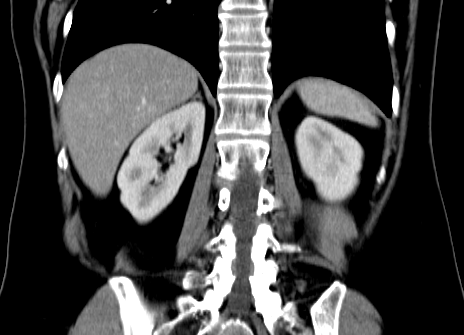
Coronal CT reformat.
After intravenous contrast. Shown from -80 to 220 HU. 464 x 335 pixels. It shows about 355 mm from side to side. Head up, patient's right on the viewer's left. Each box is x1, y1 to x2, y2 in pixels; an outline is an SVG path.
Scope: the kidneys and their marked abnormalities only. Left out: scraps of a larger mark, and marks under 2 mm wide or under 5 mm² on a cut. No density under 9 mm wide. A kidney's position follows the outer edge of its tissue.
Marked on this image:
Right kidney tissue: outline M192 102L201 103L206 111L204 122V135L197 161L187 171L178 191L167 207L153 219L148 221H138L128 211L121 201V192L117 183L121 166L125 159L128 157L133 144L152 123L162 116Z. Left kidney tissue: outline M308 116L322 119L342 130L351 136L359 144L363 151L362 168L360 170L358 184L350 196L339 204L327 202L319 194L316 185L306 175L300 164L296 147V133L300 125Z.
No focal abnormality is marked in either kidney on this image.